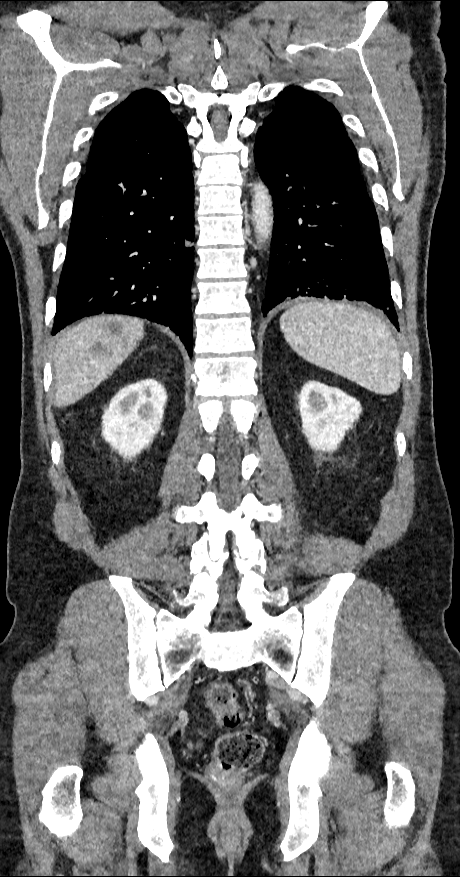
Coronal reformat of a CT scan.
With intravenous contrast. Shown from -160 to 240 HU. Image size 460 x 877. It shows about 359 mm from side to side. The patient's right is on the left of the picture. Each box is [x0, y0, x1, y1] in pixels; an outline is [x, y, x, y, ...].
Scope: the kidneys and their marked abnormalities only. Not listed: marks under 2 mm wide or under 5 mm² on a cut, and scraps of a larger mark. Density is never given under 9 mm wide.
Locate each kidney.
Right kidney tissue: outline [142, 379, 154, 379, 158, 381, 163, 386, 167, 399, 165, 401, 163, 418, 161, 420, 158, 432, 139, 455, 132, 460, 128, 460, 114, 452, 105, 441, 103, 437, 103, 417, 106, 407, 119, 390, 129, 383, 135, 383, 137, 380]. Left kidney tissue: outline [310, 380, 316, 380, 320, 383, 333, 386, 335, 388, 342, 390, 346, 394, 357, 400, 361, 406, 361, 414, 359, 418, 343, 437, 338, 448, 333, 452, 317, 451, 311, 446, 302, 429, 302, 420, 300, 414, 300, 393, 304, 385].
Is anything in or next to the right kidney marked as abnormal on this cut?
No. No focal lesion is recorded in the right kidney on this cut.
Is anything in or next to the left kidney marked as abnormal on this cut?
No. The left kidney shows no marked focal lesion here.